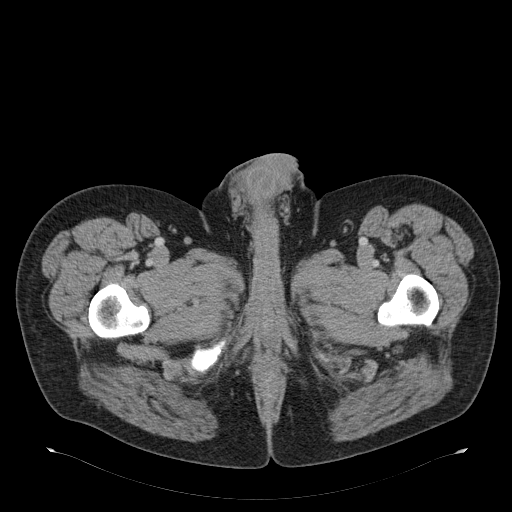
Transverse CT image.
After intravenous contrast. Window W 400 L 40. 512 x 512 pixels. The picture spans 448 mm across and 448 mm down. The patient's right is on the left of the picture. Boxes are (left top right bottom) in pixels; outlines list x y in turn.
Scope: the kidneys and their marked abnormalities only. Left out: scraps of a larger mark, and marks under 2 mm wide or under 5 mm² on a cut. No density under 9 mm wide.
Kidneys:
No kidney is on this slice, which lies roughly 29 cm below the level of the kidneys.